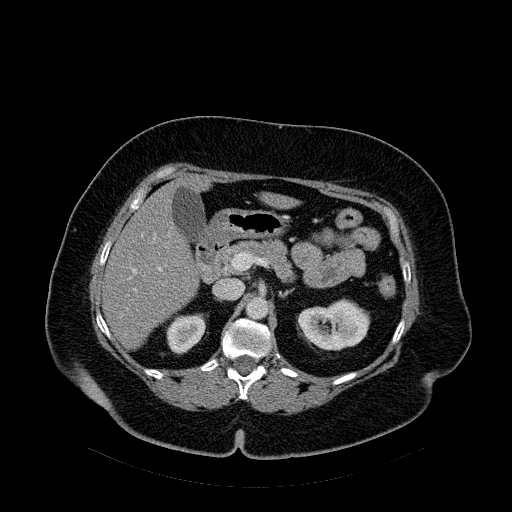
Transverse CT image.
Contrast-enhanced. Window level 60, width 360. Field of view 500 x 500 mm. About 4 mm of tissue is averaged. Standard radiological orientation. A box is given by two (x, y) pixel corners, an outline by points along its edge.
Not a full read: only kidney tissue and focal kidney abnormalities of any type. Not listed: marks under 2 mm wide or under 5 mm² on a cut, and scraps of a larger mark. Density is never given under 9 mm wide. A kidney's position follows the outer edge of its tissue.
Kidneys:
Right kidney (166, 315)-(207, 355), cut through its upper pole. Left kidney tissue: (296, 299)-(370, 352), at the level of its upper pole.
No focal abnormality is marked in either kidney on this image.